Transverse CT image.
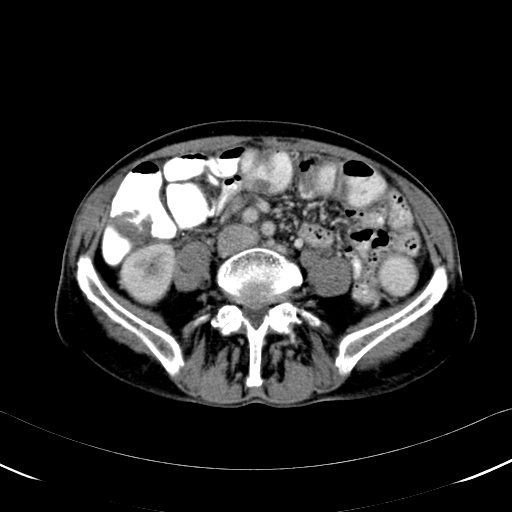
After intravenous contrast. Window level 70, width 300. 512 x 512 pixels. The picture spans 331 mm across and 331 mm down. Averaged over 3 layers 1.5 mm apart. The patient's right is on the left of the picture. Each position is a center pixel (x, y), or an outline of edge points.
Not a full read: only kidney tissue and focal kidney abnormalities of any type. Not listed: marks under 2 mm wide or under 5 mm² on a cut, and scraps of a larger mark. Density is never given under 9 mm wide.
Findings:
Right kidney tissue: outline (150, 244) (166, 244) (167, 246) (173, 247) (173, 250) (175, 251) (176, 271) (175, 275) (173, 276) (172, 282) (170, 283) (169, 289) (167, 290) (166, 294) (162, 296) (162, 299) (157, 300) (156, 302) (142, 302) (141, 300) (138, 300) (135, 297) (133, 297) (121, 285) (121, 272) (122, 268) (124, 267) (125, 263) (130, 259) (130, 257) (137, 254) (139, 249) (141, 249) (142, 247) (149, 246), cut through its lower third. No left kidney on this image.
The right kidney shows no marked focal lesion here.